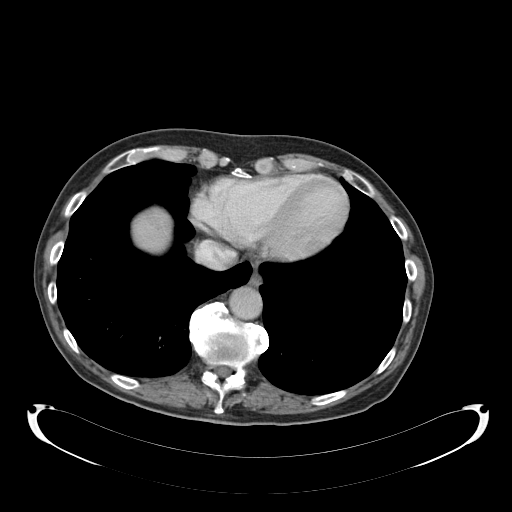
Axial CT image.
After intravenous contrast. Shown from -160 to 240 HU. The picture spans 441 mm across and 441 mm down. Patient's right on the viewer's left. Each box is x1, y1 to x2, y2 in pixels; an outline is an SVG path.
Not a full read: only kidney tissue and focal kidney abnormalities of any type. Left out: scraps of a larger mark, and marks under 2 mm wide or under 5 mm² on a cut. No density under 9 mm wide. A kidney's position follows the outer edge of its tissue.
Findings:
The slice lies above the level of the kidneys, by about 3 cm; no kidney tissue is cut.